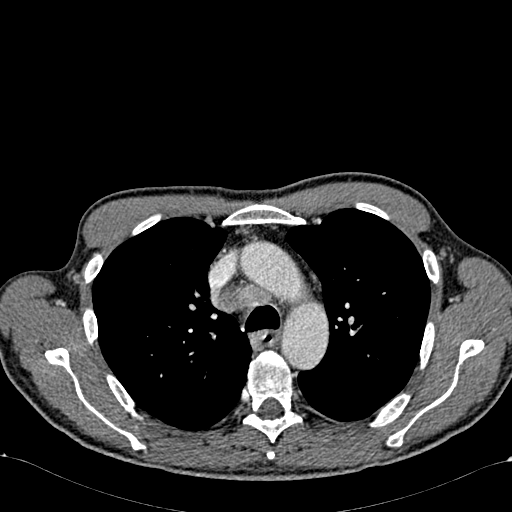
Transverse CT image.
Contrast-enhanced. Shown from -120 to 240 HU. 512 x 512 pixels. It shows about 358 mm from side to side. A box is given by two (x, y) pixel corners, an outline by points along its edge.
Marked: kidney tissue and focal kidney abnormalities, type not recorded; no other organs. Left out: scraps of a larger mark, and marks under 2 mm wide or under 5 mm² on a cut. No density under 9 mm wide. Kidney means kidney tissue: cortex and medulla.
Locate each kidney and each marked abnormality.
The slice lies above the level of the kidney, by about 19 cm; no kidney tissue is cut.